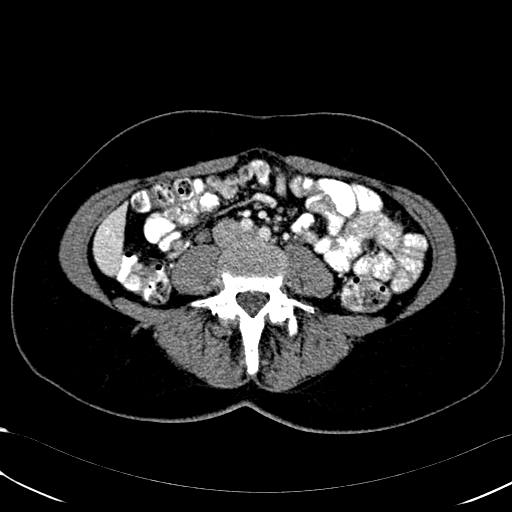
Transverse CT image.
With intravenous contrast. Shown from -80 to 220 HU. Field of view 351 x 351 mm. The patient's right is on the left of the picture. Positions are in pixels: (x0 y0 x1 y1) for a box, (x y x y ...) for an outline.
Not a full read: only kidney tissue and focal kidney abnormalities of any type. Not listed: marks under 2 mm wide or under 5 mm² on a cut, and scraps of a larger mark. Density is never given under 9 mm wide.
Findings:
This slice is less than 3 cm below the level of the kidneys and shows no kidney.